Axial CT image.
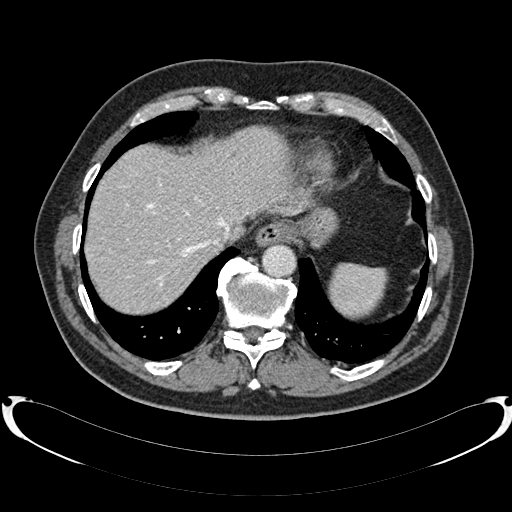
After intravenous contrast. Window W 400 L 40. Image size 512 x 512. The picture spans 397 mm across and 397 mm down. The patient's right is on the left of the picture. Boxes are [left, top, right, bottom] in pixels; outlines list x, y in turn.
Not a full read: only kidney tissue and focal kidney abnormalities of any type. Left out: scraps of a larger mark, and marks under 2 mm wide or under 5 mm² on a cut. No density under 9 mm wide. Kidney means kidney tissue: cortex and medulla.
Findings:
The slice lies above the level of the kidneys, by about 6 cm; no kidney tissue is cut.